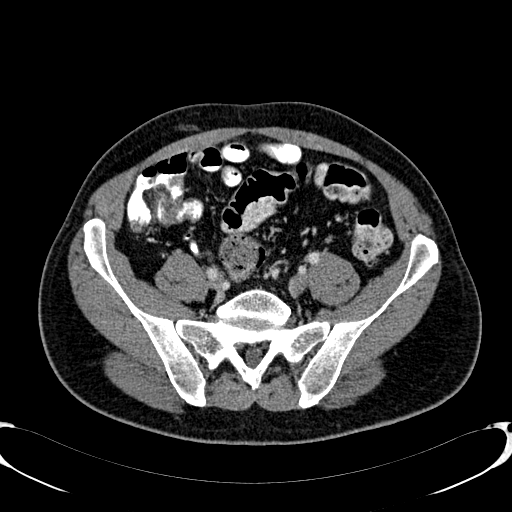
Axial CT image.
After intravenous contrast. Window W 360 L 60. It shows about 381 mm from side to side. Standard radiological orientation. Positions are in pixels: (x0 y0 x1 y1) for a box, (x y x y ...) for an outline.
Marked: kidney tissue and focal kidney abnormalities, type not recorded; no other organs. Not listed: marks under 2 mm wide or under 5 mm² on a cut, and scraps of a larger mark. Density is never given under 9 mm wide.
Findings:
The slice lies below the level of the kidneys, by about 9 cm; no kidney tissue is cut.